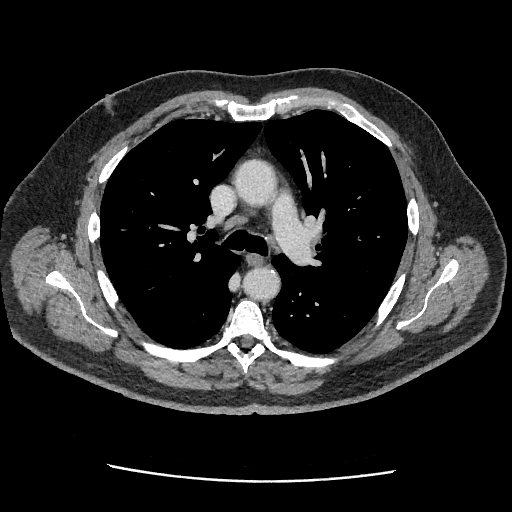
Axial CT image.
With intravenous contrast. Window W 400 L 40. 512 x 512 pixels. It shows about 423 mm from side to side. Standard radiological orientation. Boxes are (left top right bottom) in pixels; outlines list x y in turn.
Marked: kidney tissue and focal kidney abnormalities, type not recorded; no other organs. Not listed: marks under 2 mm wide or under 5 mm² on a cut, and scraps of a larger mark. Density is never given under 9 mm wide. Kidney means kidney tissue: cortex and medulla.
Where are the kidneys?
No kidney is on this slice, which lies about 17 cm above the level of the kidneys.
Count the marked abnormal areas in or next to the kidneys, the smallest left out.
None.